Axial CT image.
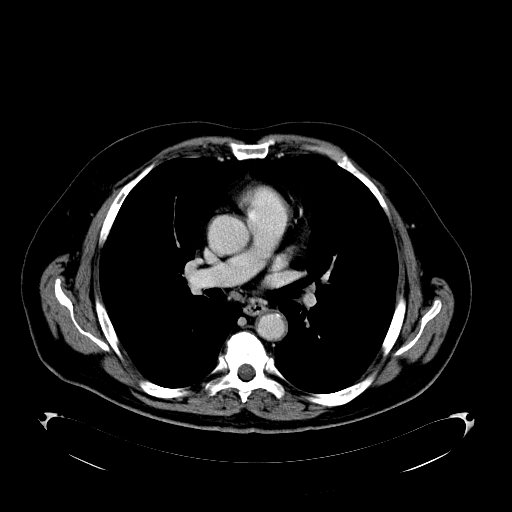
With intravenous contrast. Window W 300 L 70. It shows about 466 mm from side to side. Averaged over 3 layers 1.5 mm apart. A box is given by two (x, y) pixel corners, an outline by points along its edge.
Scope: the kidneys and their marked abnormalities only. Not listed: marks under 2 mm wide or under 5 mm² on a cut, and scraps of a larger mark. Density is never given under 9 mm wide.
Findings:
The slice lies above the level of the kidneys, by about 18 cm; no kidney tissue is cut.